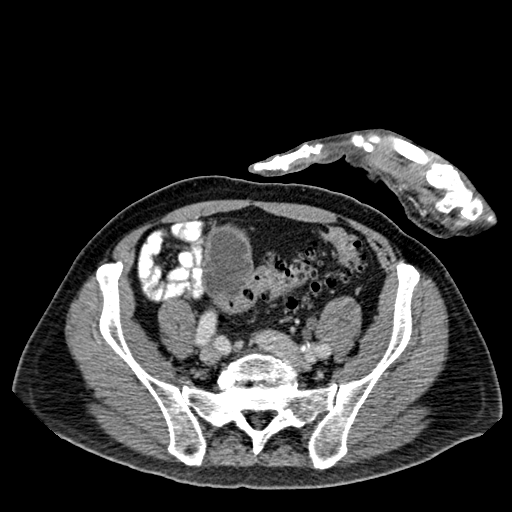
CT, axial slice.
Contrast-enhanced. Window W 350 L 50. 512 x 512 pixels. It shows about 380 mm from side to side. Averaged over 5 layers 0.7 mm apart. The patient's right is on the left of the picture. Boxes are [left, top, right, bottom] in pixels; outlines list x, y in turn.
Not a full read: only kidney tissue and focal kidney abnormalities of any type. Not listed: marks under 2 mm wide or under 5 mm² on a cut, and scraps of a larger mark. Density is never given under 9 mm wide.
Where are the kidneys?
This slice is about 6 cm below the level of the kidney and shows no kidney.
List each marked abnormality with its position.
None.